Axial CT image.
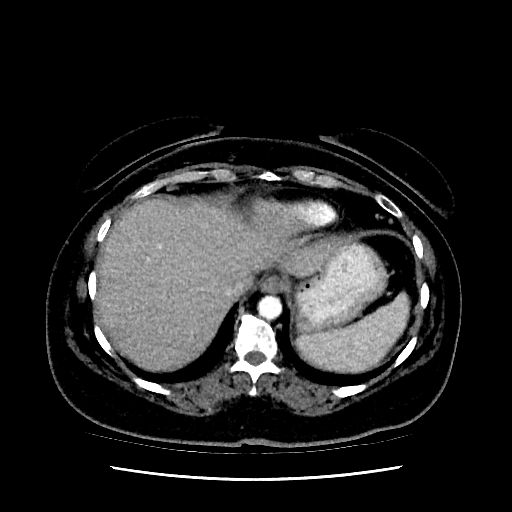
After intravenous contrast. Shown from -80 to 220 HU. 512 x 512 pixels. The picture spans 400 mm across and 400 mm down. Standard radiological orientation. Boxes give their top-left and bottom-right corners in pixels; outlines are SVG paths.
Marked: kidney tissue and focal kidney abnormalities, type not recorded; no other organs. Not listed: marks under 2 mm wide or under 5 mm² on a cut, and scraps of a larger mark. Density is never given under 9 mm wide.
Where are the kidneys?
No kidney is on this slice, which lies roughly 4 cm above the level of the kidneys.
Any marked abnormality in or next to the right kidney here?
No.
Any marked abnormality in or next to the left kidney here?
No.